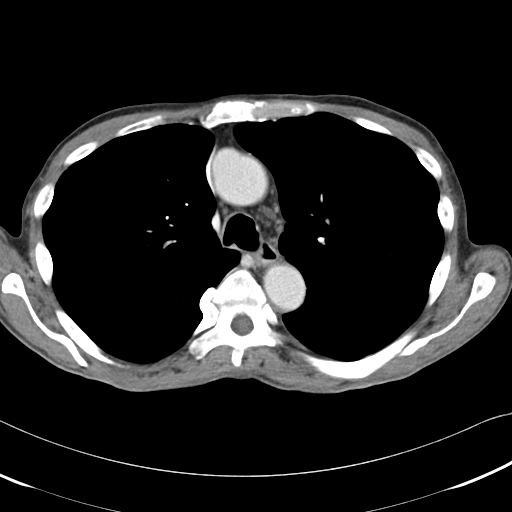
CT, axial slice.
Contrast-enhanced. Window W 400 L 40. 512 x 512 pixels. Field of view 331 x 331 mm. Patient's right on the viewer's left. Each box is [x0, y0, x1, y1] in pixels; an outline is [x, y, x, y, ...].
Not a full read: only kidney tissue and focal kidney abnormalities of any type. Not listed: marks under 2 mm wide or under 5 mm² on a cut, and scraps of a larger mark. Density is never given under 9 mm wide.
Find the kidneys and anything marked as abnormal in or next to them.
This slice is about 15 cm above the level of the kidneys and shows no kidney.